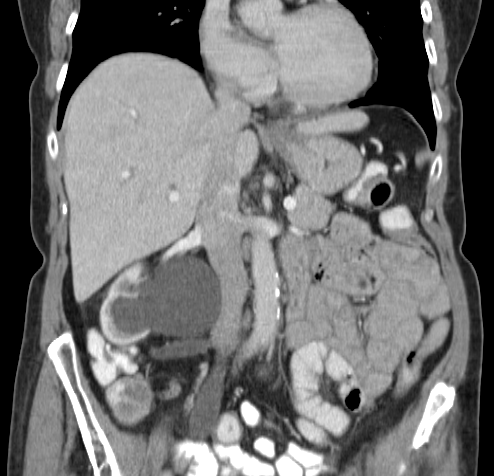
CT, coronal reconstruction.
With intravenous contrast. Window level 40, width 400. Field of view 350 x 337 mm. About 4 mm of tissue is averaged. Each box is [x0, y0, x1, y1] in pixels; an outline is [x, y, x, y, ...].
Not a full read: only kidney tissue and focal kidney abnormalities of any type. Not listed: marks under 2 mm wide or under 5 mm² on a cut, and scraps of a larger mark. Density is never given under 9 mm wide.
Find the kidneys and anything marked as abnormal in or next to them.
Right kidney tissue: [98, 264, 151, 347]. The left kidney is not seen on this cut.
The right kidney shows no marked abnormality here.